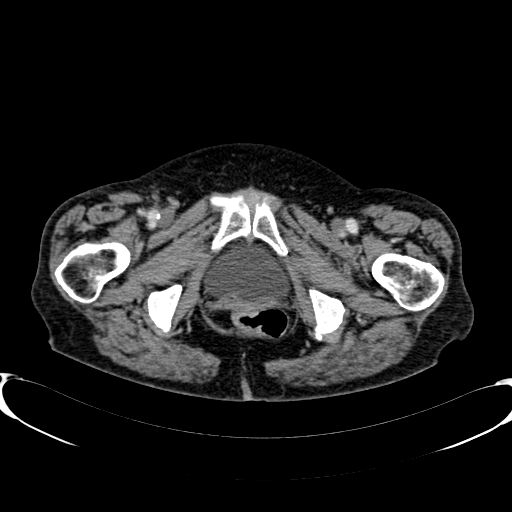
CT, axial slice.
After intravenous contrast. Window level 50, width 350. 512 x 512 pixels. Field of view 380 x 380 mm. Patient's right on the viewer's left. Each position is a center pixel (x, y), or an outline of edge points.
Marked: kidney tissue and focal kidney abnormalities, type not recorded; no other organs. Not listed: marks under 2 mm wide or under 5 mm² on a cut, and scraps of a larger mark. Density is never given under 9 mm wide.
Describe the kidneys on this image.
The slice lies below the level of the kidney, by roughly 16 cm; no kidney tissue is cut.